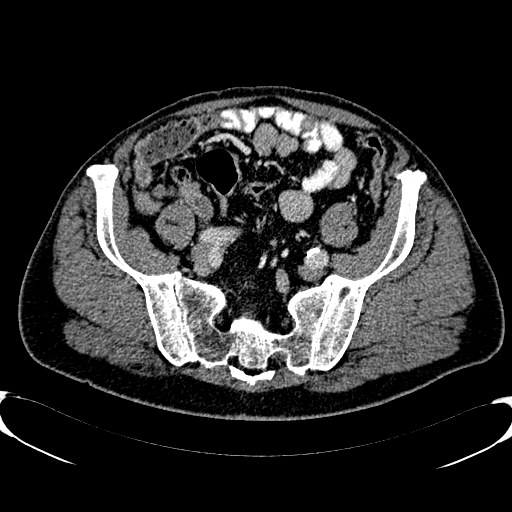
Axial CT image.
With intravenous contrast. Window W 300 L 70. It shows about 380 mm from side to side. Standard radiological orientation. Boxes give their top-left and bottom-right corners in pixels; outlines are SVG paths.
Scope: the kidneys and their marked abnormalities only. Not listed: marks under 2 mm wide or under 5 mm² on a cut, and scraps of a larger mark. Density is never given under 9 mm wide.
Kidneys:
No kidney is on this slice, which lies about 8 cm below the level of the kidneys.